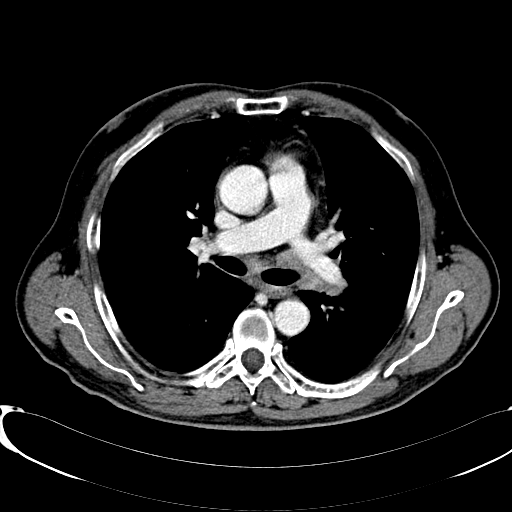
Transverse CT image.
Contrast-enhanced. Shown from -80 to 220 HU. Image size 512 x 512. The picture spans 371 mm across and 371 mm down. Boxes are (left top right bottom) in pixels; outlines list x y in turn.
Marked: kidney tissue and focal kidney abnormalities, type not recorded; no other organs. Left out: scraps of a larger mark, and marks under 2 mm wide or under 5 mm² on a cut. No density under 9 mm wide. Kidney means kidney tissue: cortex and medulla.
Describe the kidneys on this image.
The slice lies above the level of the kidneys, by roughly 15 cm; no kidney tissue is cut.